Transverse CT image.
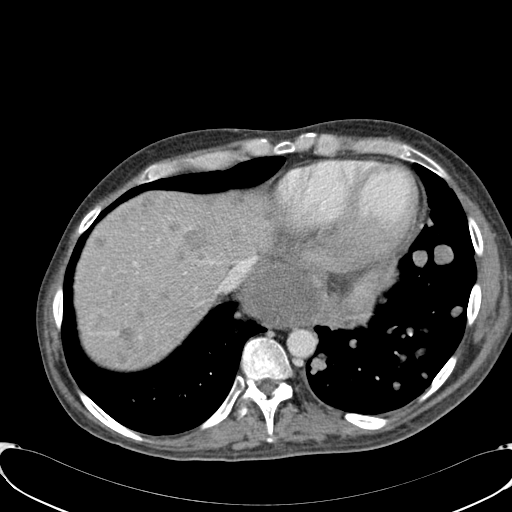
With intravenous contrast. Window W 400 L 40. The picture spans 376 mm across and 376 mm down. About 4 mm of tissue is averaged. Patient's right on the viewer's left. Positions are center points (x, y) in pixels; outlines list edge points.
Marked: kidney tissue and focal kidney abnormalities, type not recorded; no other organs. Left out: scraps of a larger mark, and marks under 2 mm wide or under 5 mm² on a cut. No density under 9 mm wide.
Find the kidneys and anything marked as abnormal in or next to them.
No kidney is on this slice, which lies roughly 7 cm above the level of the kidneys.